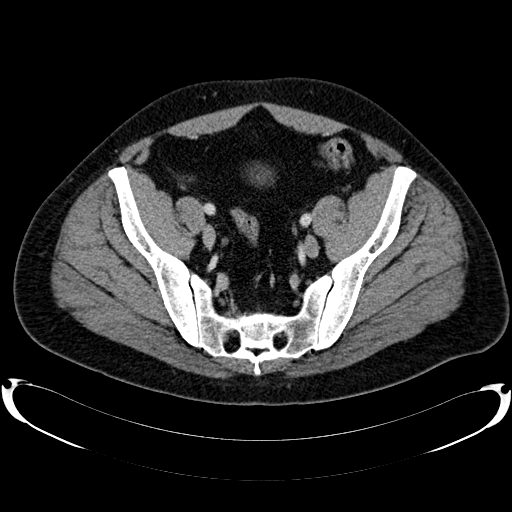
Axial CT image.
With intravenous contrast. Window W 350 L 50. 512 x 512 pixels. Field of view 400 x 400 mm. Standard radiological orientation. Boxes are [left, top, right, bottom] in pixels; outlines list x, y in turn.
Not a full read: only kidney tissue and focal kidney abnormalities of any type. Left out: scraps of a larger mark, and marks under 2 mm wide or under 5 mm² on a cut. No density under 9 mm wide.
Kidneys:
No kidney is on this slice, which lies about 12 cm below the level of the kidneys.